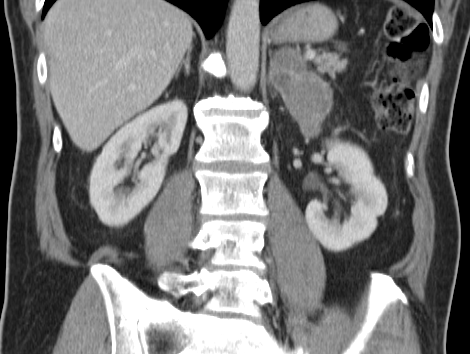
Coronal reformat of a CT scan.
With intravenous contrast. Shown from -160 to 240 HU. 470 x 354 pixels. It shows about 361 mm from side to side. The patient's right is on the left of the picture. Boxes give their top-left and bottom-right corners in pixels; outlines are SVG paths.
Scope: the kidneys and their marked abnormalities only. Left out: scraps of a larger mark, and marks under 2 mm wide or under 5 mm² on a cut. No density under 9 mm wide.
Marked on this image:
Right kidney tissue: outline M175 100L183 102L186 106L187 120L185 123L184 133L182 135L179 148L168 159L166 163L165 173L158 191L150 203L127 224L121 227H111L107 225L99 218L98 214L96 213L91 204L90 199V175L96 159L108 141L124 125H126L130 121H132L155 106Z. Left kidney tissue: outline M328 141H343L346 143H351L362 149L369 157V160L373 167L374 174L383 185L387 194L386 211L379 216L377 221V227L370 237L346 250L338 252L331 251L322 245L311 231L306 219V208L312 199H318L322 202L323 208L325 210V215L331 221L343 223L351 213V207L353 202L351 187L339 175L336 169L328 163Z.
No focal abnormality is marked in either kidney on this image.